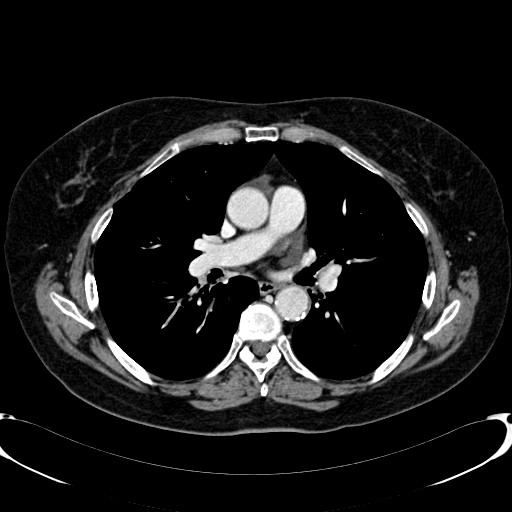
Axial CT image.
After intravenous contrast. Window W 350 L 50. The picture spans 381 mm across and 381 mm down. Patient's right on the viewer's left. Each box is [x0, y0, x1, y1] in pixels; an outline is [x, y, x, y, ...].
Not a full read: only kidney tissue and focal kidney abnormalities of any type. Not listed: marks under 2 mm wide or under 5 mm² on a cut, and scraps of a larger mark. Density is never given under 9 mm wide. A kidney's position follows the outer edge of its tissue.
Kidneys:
No kidney is on this slice, which lies about 13 cm above the level of the kidney.